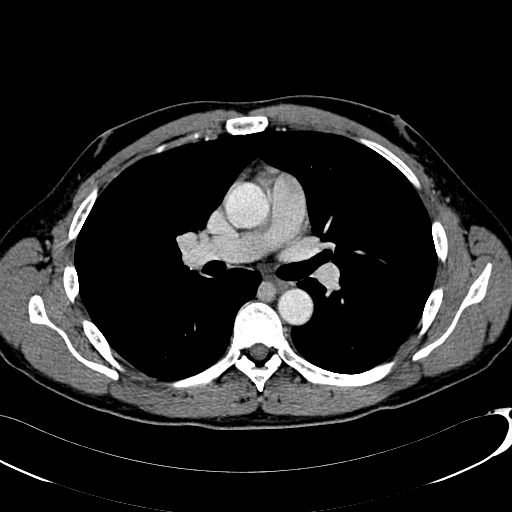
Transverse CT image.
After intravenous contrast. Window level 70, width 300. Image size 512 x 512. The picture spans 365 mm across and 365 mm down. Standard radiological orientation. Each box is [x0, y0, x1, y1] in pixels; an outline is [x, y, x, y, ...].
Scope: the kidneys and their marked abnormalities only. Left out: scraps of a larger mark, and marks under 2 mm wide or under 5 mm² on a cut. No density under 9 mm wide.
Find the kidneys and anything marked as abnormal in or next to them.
The slice lies above the level of the kidneys, by roughly 16 cm; no kidney tissue is cut.